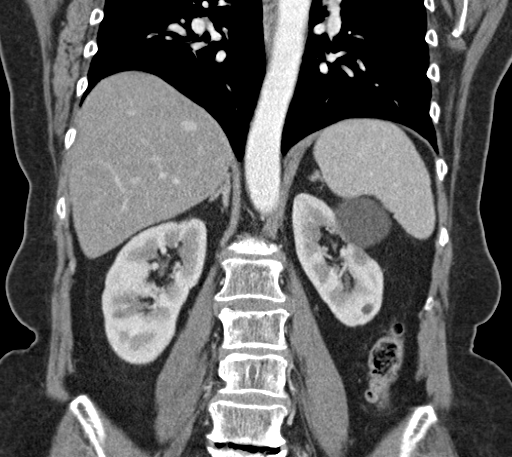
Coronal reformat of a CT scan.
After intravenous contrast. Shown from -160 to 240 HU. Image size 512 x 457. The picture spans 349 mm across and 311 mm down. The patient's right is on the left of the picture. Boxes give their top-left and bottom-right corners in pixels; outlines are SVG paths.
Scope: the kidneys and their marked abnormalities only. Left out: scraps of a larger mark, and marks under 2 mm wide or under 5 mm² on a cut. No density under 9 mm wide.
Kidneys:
The right renal parenchyma is at x1=100 y1=215 x2=209 y2=366. Left kidney tissue: outline M301 194L310 195L322 201L336 213V229L338 232L334 233L329 228H322L321 238L326 249L325 260L331 267L338 269L341 272L340 281L346 289L348 290L353 286L354 279L344 267L345 261L342 256V252L345 245L342 241L343 237L351 243L363 248L366 253L373 258L380 267L383 273L382 304L377 314L369 322L358 326H348L341 322L321 298V296L299 263V259L296 254L292 224V209L294 199Z.
| Finding | Site and notes | Size | Density | Location |
|---|---|---|---|---|
| lesion, right kidney | lateral part | 6 x 3 mm | - | x1=113 y1=312 x2=124 y2=318 |
| lesion, left kidney | lateral part | 40 x 34 mm | attenuation near 5 HU, close to water in density | outline M363 197H368L378 203L384 209L390 221V231L384 238L372 246L354 245L347 241L336 230V208L344 201L351 199H359Z |
| lesion, left kidney | lateral part | 9 x 7 mm | - | x1=360 y1=303 x2=374 y2=315 |